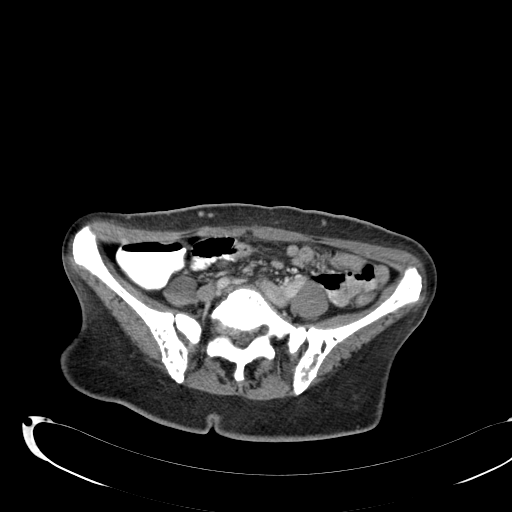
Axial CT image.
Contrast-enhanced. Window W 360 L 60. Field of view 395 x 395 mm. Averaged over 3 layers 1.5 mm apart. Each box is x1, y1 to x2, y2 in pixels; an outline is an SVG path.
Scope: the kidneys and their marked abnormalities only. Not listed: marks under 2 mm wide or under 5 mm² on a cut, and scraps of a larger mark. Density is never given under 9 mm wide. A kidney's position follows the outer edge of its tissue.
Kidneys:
No kidney is on this slice, which lies less than 3 cm below the level of the kidneys.